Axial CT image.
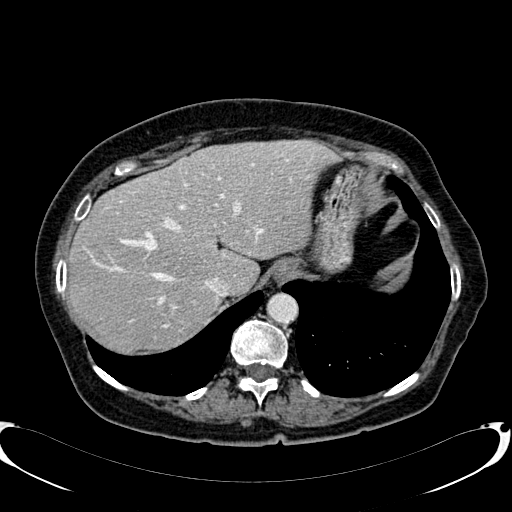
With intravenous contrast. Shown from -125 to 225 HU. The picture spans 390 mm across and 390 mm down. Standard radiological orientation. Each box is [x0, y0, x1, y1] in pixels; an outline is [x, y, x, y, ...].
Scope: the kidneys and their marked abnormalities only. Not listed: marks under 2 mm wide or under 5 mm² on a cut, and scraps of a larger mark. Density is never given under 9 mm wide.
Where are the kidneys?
No kidney is on this slice, which lies roughly 3 cm above the level of the kidney.
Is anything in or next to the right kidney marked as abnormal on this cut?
No.
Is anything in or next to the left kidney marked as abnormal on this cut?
No.